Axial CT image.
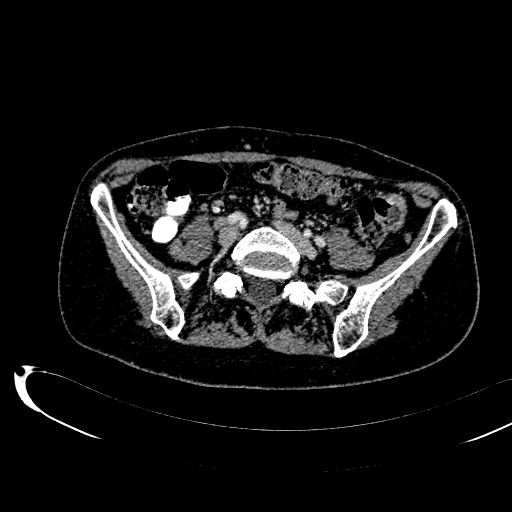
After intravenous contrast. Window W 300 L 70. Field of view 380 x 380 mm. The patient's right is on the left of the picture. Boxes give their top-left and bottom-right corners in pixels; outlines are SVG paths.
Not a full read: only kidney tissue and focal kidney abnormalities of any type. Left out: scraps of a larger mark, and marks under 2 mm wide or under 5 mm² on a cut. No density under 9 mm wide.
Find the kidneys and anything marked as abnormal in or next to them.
This slice is about 7 cm below the level of the kidneys and shows no kidney.